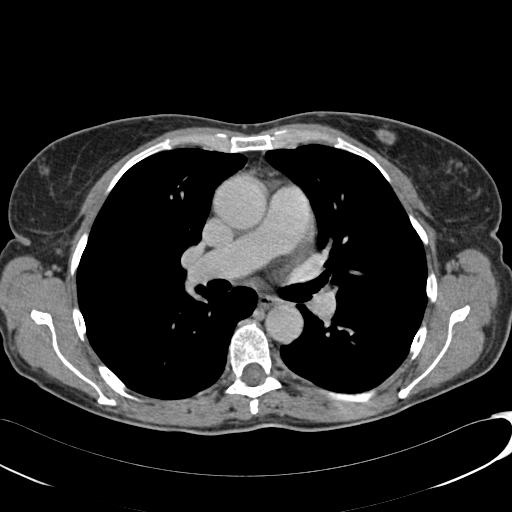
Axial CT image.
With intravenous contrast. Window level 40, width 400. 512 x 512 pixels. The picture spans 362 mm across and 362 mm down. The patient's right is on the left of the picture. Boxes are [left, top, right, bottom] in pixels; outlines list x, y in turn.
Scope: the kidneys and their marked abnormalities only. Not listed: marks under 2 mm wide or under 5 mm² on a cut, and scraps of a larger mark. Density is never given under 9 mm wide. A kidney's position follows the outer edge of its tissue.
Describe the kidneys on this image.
The slice lies above the level of the kidneys, by roughly 12 cm; no kidney tissue is cut.